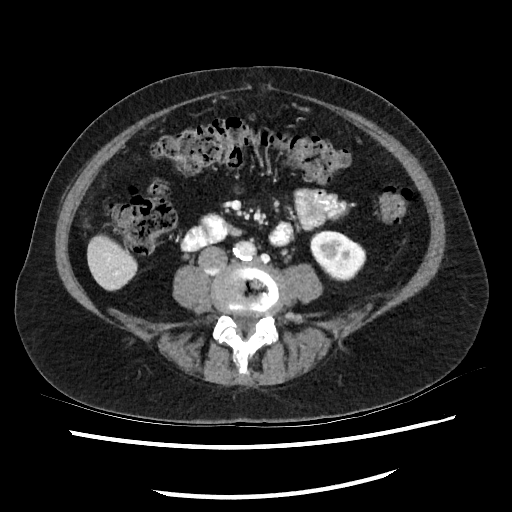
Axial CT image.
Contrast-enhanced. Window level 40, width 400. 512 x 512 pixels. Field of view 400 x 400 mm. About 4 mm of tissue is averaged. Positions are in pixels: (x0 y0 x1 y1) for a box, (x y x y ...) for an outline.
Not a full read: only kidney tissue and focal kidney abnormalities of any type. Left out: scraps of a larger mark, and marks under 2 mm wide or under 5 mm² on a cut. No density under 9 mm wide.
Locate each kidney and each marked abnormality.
The right kidney is not seen on this cut. Left kidney tissue: outline (324 232 339 233 346 237 352 243 359 245 364 250 366 260 364 264 350 279 341 279 329 273 325 268 323 268 320 265 319 261 315 257 313 249 311 247 311 241 319 233); the slice crosses its lower third.
No focal abnormality is marked in the left kidney on this image.